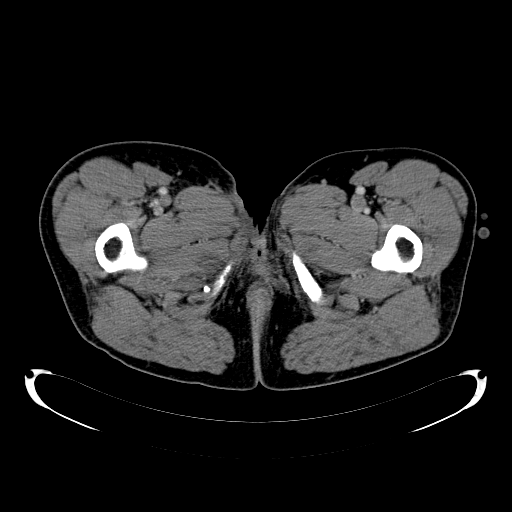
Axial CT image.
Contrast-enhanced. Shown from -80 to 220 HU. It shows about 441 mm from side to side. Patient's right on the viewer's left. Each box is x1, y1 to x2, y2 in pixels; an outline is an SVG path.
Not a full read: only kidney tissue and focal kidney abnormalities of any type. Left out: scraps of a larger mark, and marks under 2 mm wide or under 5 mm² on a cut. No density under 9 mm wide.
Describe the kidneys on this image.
The slice lies below the level of the kidneys, by about 22 cm; no kidney tissue is cut.